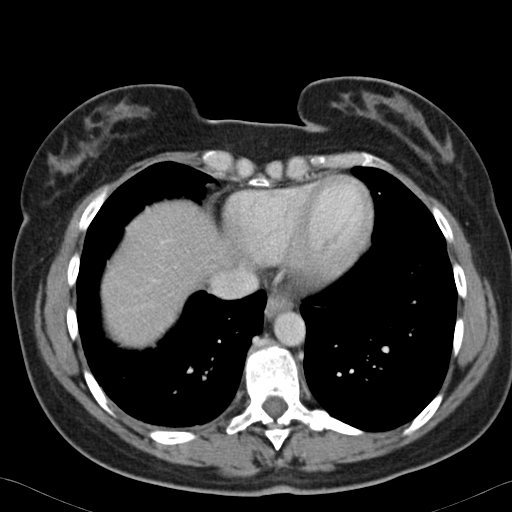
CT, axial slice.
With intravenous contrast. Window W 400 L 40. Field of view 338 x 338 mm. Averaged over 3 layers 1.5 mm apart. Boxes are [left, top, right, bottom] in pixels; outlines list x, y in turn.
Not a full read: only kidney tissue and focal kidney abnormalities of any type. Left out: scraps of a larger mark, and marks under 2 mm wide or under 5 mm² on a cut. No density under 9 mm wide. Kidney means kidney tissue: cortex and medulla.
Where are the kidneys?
No kidney is on this slice, which lies roughly 4 cm above the level of the kidneys.
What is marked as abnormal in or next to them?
None.